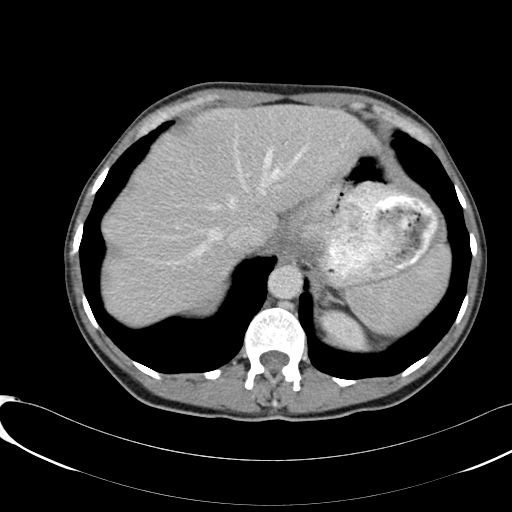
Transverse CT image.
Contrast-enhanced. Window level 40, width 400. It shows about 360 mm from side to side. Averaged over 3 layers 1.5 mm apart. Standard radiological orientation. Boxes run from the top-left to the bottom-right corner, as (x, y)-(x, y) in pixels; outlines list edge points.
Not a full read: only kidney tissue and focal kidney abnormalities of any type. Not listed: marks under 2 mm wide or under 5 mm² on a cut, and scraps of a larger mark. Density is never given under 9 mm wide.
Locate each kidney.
The right kidney is not seen on this cut. The left renal parenchyma is at (320, 310)-(368, 350), cut through its upper pole.
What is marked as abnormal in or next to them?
No abnormality is recorded in the left kidney on this cut.